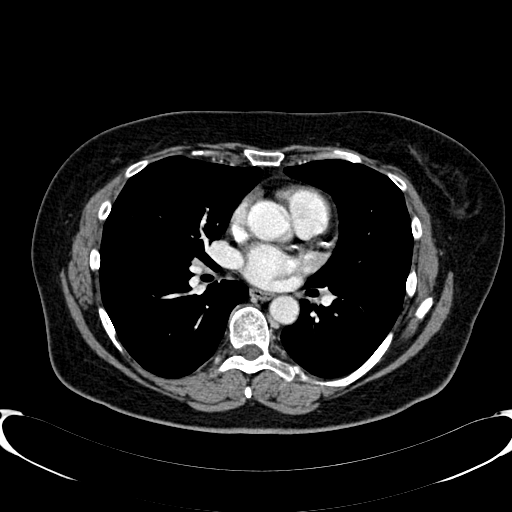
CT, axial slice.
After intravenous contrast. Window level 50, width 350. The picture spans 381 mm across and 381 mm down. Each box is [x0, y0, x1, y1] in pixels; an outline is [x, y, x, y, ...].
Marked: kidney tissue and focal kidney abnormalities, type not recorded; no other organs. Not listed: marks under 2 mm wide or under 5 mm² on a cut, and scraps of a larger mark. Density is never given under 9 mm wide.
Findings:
No kidney is on this slice, which lies about 14 cm above the level of the kidneys.